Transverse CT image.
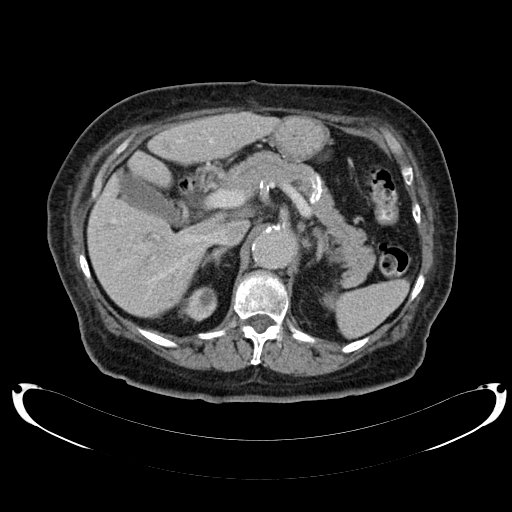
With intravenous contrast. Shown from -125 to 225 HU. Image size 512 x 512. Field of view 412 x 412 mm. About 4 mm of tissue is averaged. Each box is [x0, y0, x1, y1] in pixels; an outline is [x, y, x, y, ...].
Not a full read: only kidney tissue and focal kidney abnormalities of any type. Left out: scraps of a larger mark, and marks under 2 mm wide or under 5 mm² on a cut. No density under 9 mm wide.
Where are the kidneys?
Right kidney tissue: outline [203, 287, 208, 287, 208, 289, 204, 291, 200, 296, 200, 303, 203, 306, 207, 306, 213, 301, 214, 296, 210, 288, 213, 288, 216, 291, 217, 304, 214, 312, 210, 316, 205, 318, 203, 321, 196, 321, 195, 319, 186, 316, 190, 301, 188, 299, 191, 295, 191, 293, 195, 290, 198, 290, 199, 288], at the level of its upper third. Left kidney [320, 291, 335, 310].
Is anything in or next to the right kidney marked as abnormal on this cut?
Yes. The right kidney has an abnormality of 11 x 8 mm, lateral part, at [178, 298, 191, 313]. 14 x 11 mm abnormality of the right kidney, at [199, 288, 215, 307]; mean about 30 HU, hypodense to the adjacent parenchyma (95 HU).
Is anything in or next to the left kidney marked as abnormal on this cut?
No. No focal abnormality is marked in the left kidney on this image.